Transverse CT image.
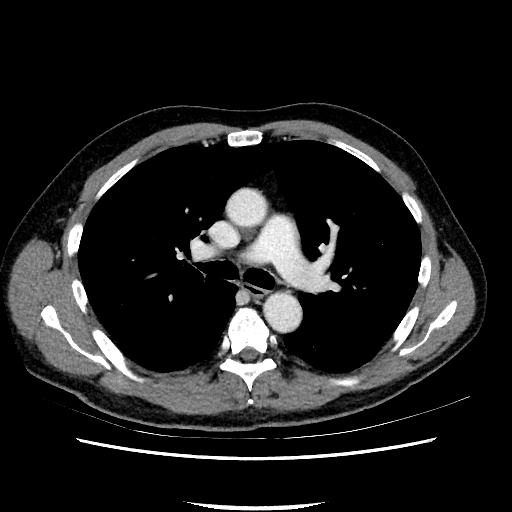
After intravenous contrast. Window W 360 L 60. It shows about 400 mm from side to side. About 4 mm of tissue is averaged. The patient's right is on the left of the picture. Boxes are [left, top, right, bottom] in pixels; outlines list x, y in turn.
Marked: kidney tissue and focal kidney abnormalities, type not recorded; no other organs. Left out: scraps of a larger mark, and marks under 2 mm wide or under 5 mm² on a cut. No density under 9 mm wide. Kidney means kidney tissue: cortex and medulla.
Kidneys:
No kidney is on this slice, which lies roughly 16 cm above the level of the kidneys.